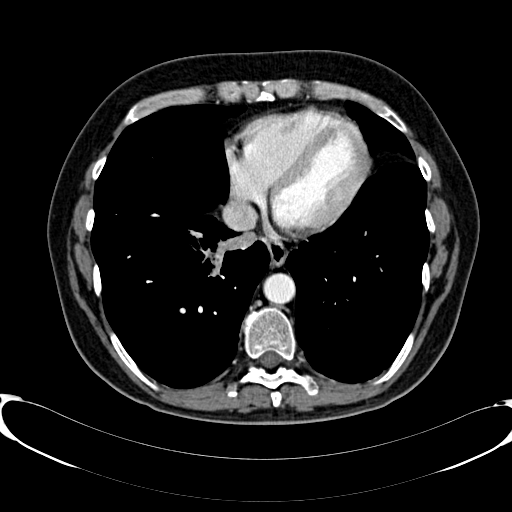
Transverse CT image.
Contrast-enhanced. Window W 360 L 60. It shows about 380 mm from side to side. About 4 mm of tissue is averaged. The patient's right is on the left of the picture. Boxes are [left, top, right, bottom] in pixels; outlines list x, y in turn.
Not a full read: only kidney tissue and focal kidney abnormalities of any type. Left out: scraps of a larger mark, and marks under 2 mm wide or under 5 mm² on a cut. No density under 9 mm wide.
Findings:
No kidney is on this slice, which lies roughly 10 cm above the level of the kidneys.